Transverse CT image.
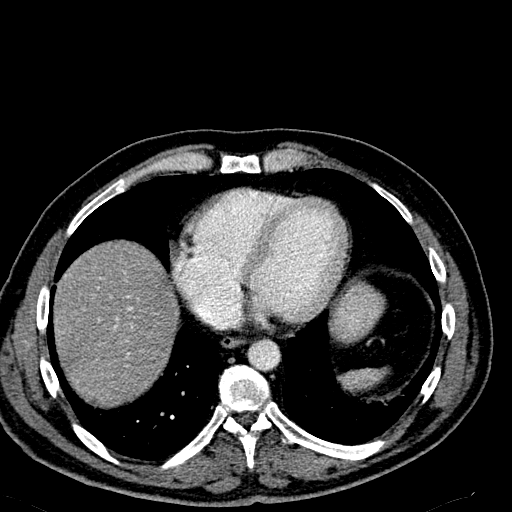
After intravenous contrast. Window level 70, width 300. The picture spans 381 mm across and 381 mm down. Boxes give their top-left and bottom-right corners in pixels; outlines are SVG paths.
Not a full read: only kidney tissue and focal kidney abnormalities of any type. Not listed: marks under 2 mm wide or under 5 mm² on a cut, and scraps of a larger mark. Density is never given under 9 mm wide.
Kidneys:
The slice lies above the level of the kidneys, by roughly 9 cm; no kidney tissue is cut.